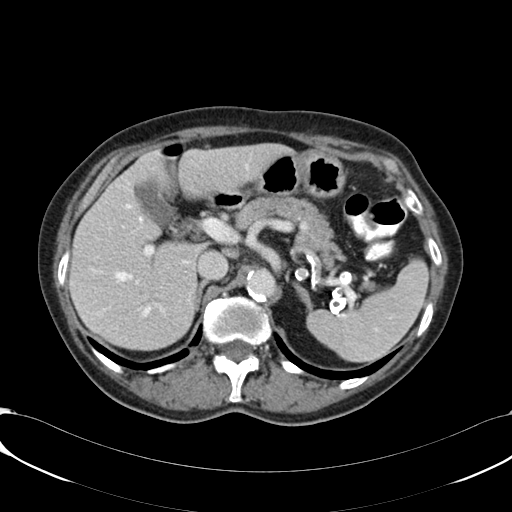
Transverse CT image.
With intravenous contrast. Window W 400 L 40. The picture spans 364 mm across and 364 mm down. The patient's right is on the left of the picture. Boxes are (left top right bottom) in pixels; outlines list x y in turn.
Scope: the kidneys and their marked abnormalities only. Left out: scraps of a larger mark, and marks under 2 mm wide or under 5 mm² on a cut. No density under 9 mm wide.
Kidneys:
This slice is less than 3 cm above the level of the kidneys and shows no kidney.